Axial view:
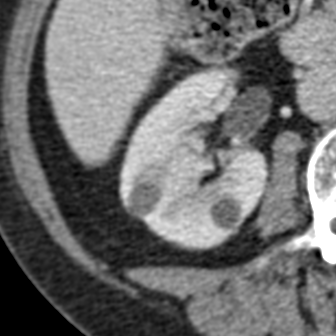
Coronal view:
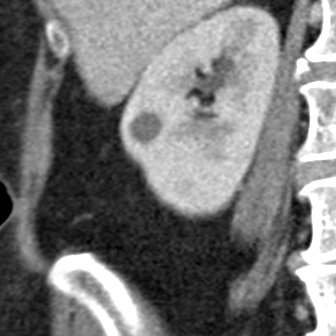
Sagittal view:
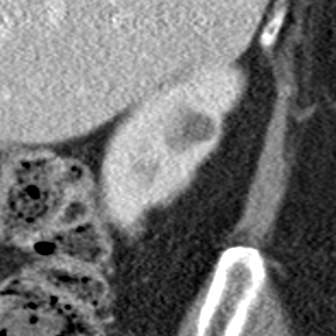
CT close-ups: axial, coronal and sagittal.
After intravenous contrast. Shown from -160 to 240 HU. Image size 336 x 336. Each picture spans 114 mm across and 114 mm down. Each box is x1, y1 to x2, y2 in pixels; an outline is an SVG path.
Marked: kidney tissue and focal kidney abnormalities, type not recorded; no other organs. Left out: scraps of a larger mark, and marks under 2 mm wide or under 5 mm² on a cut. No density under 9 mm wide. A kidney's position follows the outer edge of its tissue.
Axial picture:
Right kidney tissue: outline M224 69L232 71L235 78L233 84L235 89L232 100H217L215 102L212 118L195 126V129L191 131L195 134V138L188 143V147L192 152L198 154L205 160V172L199 180L200 186L205 188L221 177L225 165L230 160L233 151L254 150L258 155L265 158V188L257 205L244 220L240 219L241 212L238 204L231 197L224 195L216 197L213 200L210 211L211 215L220 227L229 231V236L219 246L208 248L180 246L177 242L166 239L161 234L151 230L143 217L156 206L162 195L161 189L153 183L146 181L141 182L135 185L129 200L124 201L119 196L120 173L123 169L124 159L128 155L133 133L145 116L167 92L174 87H177L183 80L189 78L192 74L207 71H222Z; the slice crosses its middle third.
The right kidney has an abnormality of 13 x 11 mm, posterolateral part, at x1=124 y1=179 x2=164 y2=218; average density 30 HU, darker than the nearby kidney tissue (about 125 HU). Abnormality of the right kidney, posteromedial part, 13 x 10 mm, at x1=208 y1=193 x2=243 y2=233; attenuation near 5 HU, close to water in density, lower than the kidney tissue beside it (about 130 HU).
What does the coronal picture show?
The right renal parenchyma is at x1=117 y1=0 x2=283 y2=217.
12 x 10 mm abnormality of the right kidney, lateral middle third, at x1=128 y1=110 x2=165 y2=145.
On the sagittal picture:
Right kidney tissue: outline M214 62L229 63L240 73L242 84L238 100L225 114L220 127H216L210 118L200 113L190 112L186 114L182 117L183 127L181 133L178 136L170 137L168 141L173 145H184L216 137V144L194 171L187 183L172 198L146 209L140 219L132 226H124L115 221L110 214L105 200L104 161L116 131L141 103L157 91L185 78L193 69Z.
Abnormality of the right kidney, posterior middle third, 17 x 11 mm, at x1=165 y1=110 x2=217 y2=148.
Axial x1=124 y1=179 x2=164 y2=218, coronal x1=128 y1=110 x2=165 y2=145 and sagittal x1=165 y1=110 x2=217 y2=148 show the same abnormality: right kidney, posterolateral middle third, transverse 12 mm, AP 16 mm, craniocaudal 12 mm.